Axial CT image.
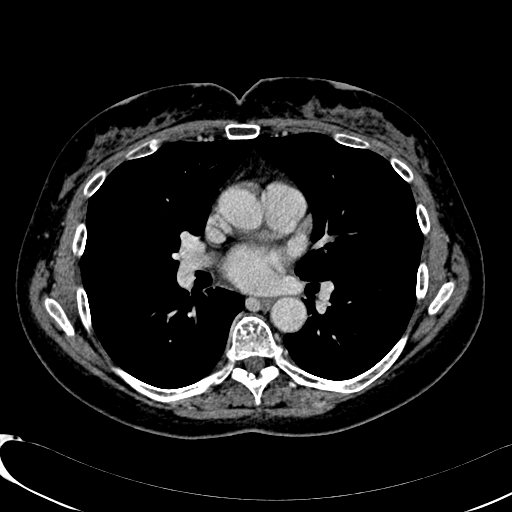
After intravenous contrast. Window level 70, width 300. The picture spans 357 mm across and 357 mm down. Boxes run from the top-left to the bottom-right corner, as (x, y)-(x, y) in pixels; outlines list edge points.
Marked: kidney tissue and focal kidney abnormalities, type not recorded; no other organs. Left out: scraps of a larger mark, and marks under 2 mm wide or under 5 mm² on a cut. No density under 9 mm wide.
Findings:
No kidney is on this slice, which lies roughly 13 cm above the level of the kidneys.